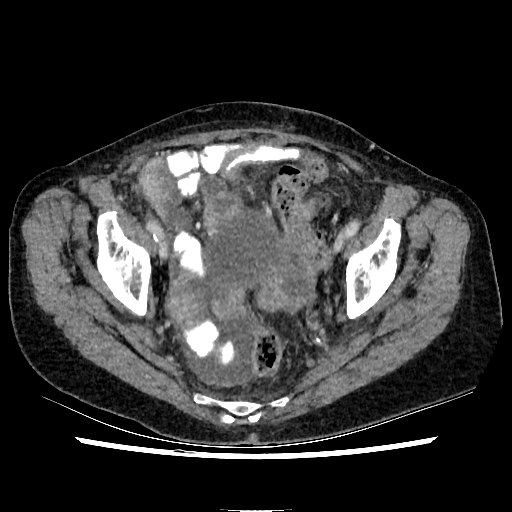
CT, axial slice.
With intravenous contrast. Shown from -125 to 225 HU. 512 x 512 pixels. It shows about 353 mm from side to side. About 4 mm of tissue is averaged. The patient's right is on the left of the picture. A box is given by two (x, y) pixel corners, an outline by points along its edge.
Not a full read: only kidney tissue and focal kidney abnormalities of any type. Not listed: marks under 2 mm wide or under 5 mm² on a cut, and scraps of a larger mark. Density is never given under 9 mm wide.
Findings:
No kidney is on this slice, which lies roughly 12 cm below the level of the kidneys.